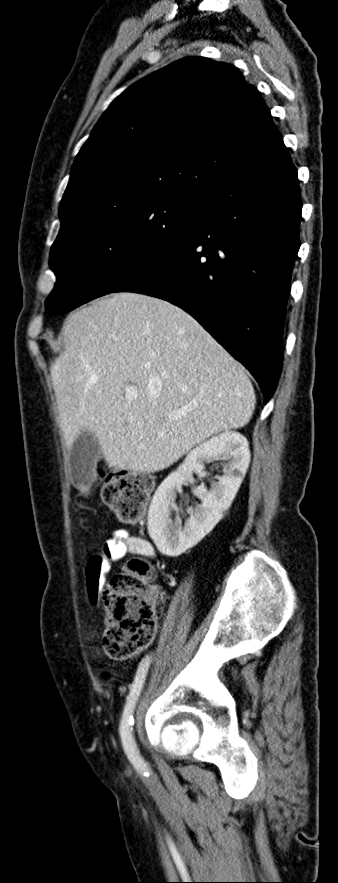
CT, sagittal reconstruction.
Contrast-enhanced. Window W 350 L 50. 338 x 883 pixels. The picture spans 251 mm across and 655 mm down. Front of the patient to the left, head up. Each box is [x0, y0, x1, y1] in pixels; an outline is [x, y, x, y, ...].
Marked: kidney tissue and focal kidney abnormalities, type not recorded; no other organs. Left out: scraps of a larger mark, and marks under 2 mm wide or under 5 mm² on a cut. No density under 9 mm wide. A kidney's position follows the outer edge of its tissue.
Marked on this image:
Right kidney [146, 430, 253, 558].
Focal abnormality of the right kidney, at [221, 508, 230, 519]; only its edge is cut here. Focal abnormality of the right kidney, posterior upper pole, 8 by 6 mm, at [230, 468, 243, 478].